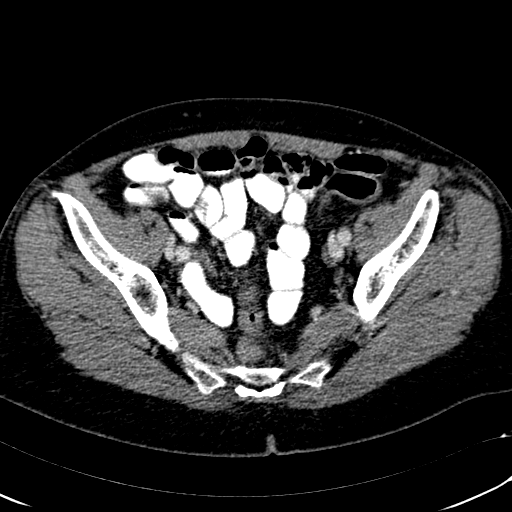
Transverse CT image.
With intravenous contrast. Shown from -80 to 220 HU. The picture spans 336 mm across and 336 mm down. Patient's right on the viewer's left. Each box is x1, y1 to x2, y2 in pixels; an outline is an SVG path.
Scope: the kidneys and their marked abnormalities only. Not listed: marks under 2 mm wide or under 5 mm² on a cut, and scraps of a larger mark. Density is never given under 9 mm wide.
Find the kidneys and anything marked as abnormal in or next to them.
No kidney is on this slice, which lies roughly 11 cm below the level of the kidneys.